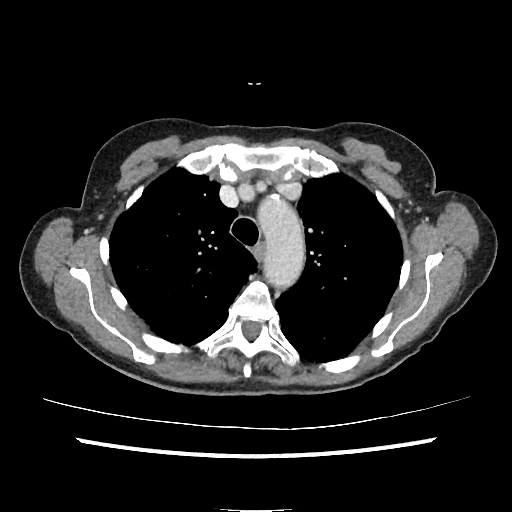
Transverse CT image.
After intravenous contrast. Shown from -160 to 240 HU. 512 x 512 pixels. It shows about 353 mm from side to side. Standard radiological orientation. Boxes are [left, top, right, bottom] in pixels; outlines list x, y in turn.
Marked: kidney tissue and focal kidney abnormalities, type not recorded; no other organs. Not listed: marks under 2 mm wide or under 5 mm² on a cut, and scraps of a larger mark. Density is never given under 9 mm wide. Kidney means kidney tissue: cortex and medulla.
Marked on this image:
No kidney is on this slice, which lies roughly 19 cm above the level of the kidneys.